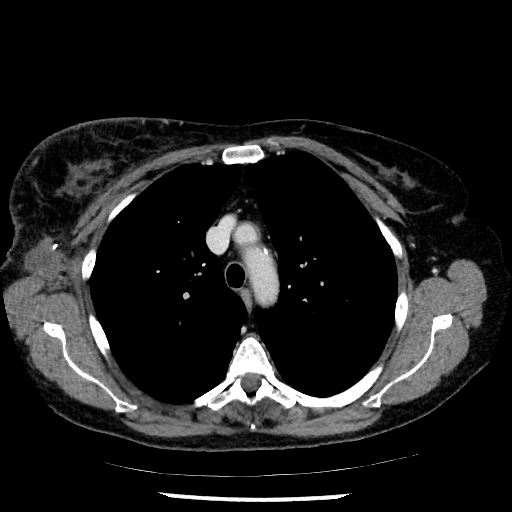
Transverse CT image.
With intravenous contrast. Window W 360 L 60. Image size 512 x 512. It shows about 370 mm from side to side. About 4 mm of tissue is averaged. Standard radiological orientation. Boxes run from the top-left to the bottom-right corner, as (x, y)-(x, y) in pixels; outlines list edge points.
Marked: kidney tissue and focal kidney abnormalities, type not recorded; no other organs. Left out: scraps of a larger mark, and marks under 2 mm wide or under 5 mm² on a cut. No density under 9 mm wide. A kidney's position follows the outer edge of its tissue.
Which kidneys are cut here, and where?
No kidney is on this slice, which lies roughly 20 cm above the level of the kidneys.
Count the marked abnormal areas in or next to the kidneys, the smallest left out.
None.